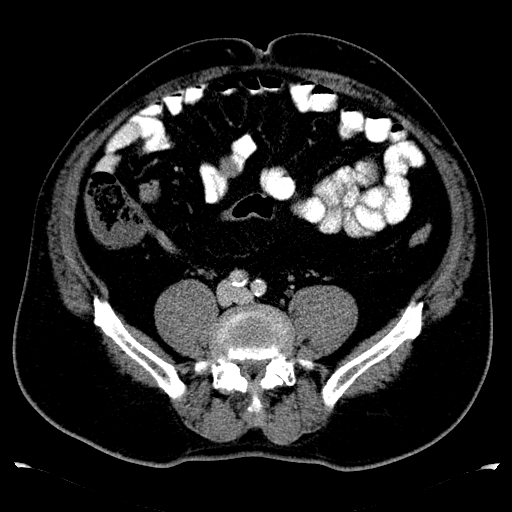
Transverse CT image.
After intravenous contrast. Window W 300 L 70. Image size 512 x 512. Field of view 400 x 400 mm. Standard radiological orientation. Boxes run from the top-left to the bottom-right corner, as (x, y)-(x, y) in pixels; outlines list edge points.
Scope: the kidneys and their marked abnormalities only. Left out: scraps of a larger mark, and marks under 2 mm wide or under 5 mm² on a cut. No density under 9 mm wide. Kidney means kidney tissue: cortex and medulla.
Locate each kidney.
This slice is about 4 cm below the level of the kidneys and shows no kidney.
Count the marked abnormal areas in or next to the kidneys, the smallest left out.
None.